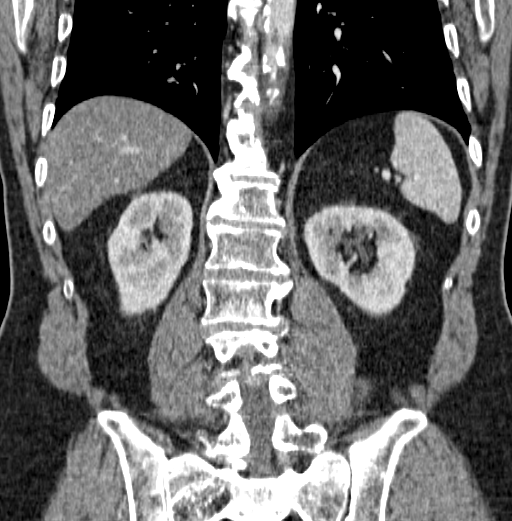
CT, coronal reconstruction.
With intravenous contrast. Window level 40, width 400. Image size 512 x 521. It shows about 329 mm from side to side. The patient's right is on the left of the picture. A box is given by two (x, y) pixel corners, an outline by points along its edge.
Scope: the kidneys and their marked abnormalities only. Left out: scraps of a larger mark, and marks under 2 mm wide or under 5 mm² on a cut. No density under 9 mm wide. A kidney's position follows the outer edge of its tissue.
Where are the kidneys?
Right kidney (107, 189)-(194, 315). Left kidney (303, 201)-(415, 315).
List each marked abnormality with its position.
No focal abnormality is marked in either kidney on this image.